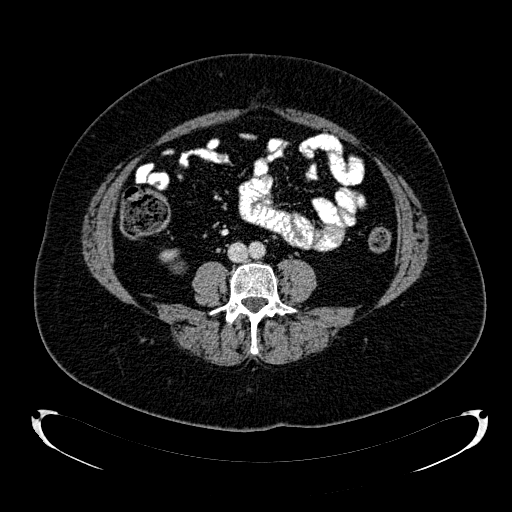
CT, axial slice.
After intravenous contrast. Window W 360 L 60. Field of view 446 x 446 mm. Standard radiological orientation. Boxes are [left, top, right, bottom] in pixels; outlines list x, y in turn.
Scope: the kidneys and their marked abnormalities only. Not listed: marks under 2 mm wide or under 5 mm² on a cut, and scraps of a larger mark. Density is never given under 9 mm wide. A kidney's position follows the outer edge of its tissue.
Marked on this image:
Right kidney tissue: outline [164, 250, 177, 250, 177, 252, 182, 257, 182, 260, 177, 260, 172, 264, 169, 264, 167, 262, 163, 262, 160, 259, 160, 255]; the slice crosses its lower pole. The left kidney ends at about this level.
Abnormality of the right kidney, 16 x 14 mm, at [168, 259, 188, 276]; average density 5 HU, darker than the nearby kidney tissue (about 55 HU).